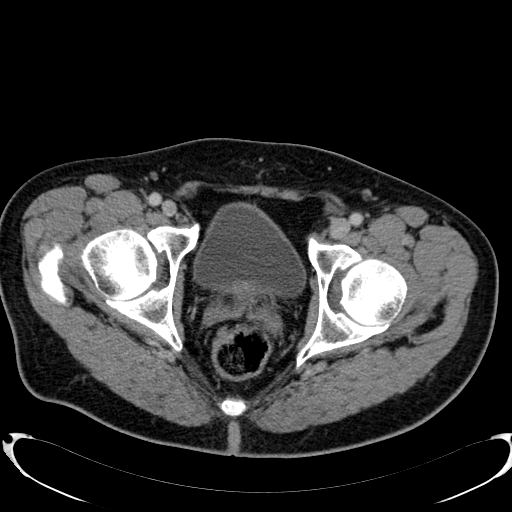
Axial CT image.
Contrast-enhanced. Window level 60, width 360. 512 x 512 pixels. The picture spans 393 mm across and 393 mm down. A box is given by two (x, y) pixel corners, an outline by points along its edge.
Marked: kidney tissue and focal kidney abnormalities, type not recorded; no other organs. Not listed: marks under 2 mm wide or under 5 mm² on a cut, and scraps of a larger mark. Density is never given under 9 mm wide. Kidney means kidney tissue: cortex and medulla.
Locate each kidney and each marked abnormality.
No kidney is on this slice, which lies about 17 cm below the level of the kidneys.